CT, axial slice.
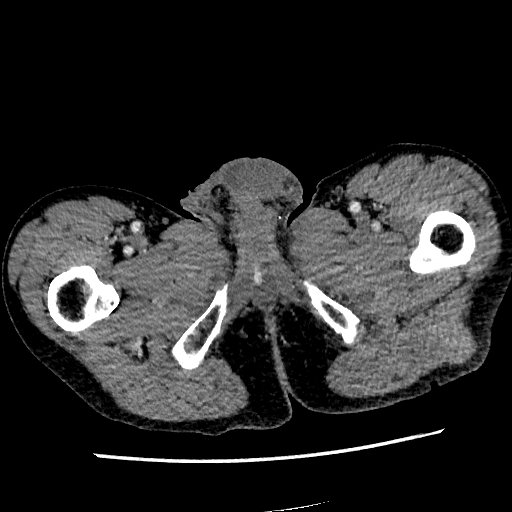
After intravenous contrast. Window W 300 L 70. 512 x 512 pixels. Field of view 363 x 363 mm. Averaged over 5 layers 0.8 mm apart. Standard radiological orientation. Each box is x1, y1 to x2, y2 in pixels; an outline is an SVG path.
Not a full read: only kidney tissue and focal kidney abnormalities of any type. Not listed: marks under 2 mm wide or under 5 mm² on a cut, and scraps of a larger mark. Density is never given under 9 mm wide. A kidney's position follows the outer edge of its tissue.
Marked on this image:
This slice is roughly 22 cm below the level of the kidneys and shows no kidney.